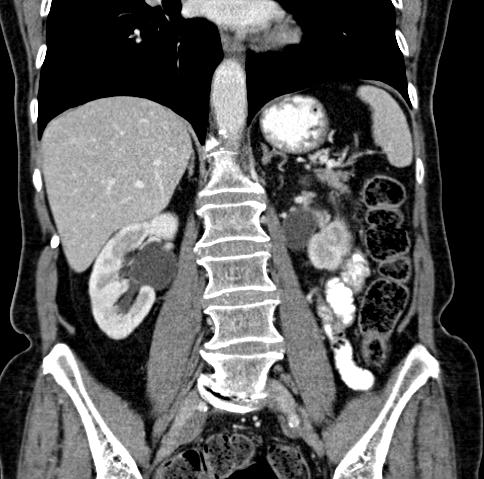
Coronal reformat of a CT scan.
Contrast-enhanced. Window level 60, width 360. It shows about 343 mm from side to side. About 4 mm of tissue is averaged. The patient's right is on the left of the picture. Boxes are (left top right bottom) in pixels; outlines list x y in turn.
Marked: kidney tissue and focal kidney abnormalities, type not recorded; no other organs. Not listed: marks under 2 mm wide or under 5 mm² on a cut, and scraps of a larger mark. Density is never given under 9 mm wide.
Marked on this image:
Right kidney tissue: outline (164 213 170 213 174 215 177 220 177 228 174 237 171 240 166 240 163 238 158 239 152 234 149 235 145 238 143 246 141 248 132 251 126 255 120 269 120 278 122 280 127 281 126 289 117 301 117 304 122 311 126 310 130 306 136 299 141 287 145 285 153 287 155 292 154 302 143 321 129 336 125 339 113 339 107 335 96 322 95 317 93 315 92 302 89 296 89 280 92 274 96 257 107 241 127 224 135 221 146 221). Left kidney tissue: outline (335 217 343 217 346 219 347 225 353 238 351 244 351 250 340 267 337 269 332 271 318 270 313 266 310 261 308 253 308 242 309 239 319 231 319 222 330 222).
No focal abnormality is marked in either kidney on this image.